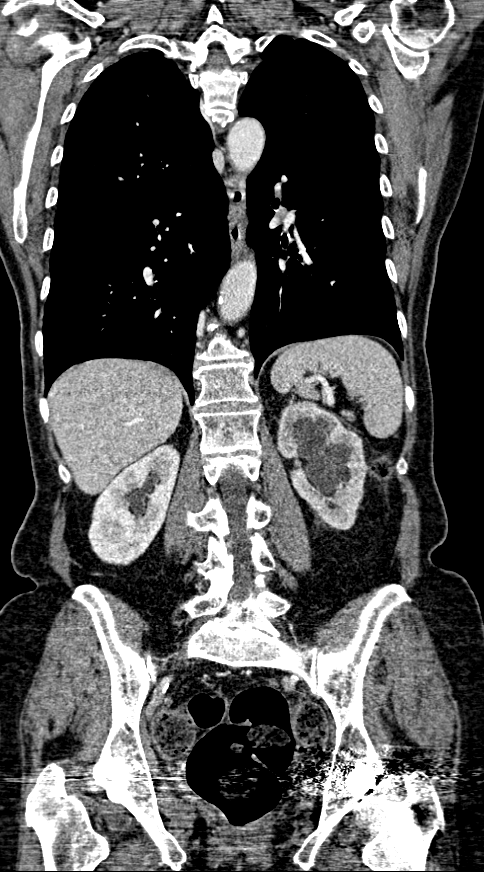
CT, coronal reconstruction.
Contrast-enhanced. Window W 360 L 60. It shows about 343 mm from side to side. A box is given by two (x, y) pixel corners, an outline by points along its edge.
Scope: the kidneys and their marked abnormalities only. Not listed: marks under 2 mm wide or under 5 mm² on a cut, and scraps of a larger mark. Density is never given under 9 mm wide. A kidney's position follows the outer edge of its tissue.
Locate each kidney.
The right renal parenchyma is at (87, 441)-(182, 568). The left renal parenchyma is at (276, 400)-(370, 532).
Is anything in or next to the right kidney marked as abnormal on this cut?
Yes. The right kidney has a focal abnormality of 8 by 5 mm, at (126, 482)-(139, 491).
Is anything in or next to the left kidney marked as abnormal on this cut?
No. No focal abnormality is recorded in the left kidney on this cut.